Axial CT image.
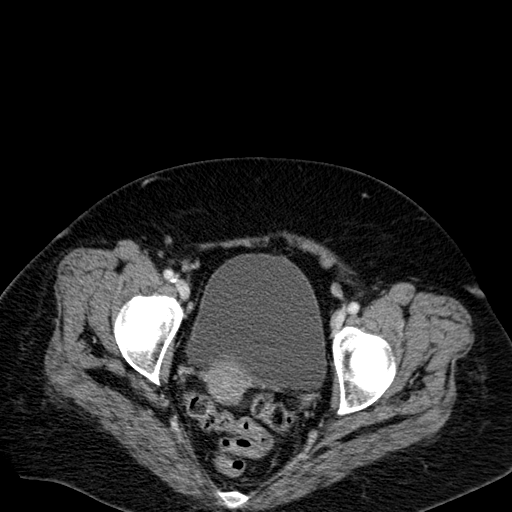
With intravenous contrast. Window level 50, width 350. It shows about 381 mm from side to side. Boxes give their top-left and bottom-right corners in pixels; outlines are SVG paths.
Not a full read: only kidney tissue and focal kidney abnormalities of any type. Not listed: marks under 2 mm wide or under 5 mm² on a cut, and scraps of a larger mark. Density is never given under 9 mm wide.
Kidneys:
No kidney is on this slice, which lies roughly 14 cm below the level of the kidneys.